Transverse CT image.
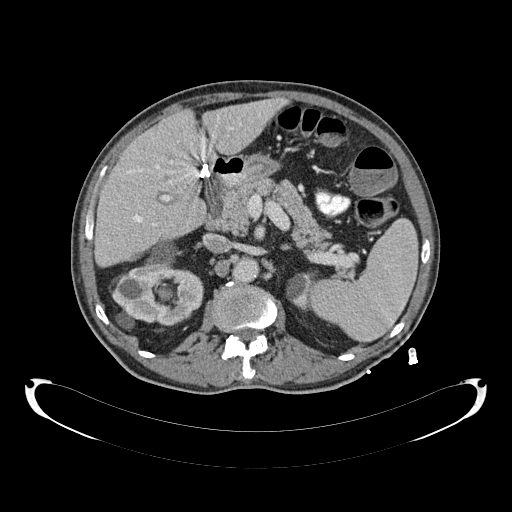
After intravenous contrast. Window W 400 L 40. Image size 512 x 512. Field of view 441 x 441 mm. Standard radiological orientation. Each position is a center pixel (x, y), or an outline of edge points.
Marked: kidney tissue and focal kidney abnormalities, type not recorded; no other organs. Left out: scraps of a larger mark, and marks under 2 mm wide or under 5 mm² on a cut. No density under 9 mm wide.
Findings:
Right kidney tissue: outline (157, 264) (171, 264) (174, 270) (189, 272) (193, 274) (202, 285) (203, 296) (200, 306) (193, 311) (187, 319) (181, 322) (164, 325) (159, 322) (143, 322) (134, 319) (132, 316) (123, 310) (113, 298) (115, 286) (118, 280) (123, 275) (130, 270) (140, 266) (146, 267). Left kidney tissue: outline (302, 272) (308, 272) (311, 276) (309, 310) (306, 312) (302, 312) (304, 310) (303, 310) (299, 310) (290, 302) (290, 300) (295, 300) (303, 292) (307, 286) (308, 283) (307, 278); the slice crosses its upper pole.
20 mm lesion of the right kidney, posterolateral part, at center (125, 321); average density 5 HU, close to water in density. 22 mm lesion of the right kidney, lateral part, outline (128, 278) (137, 279) (138, 282) (141, 285) (143, 293) (140, 299) (135, 300) (128, 299) (118, 291) (118, 287) (122, 281); about 10 HU inside, close to water in density, hypodense to the adjacent parenchyma (105 HU). 34 mm lesion of the right kidney, anterior part, outline (159, 239) (169, 239) (172, 240) (175, 243) (177, 248) (177, 254) (173, 264) (158, 264) (143, 267) (144, 261) (150, 256) (153, 244); average density 15 HU, near water density, lower than the kidney tissue beside it (about 90 HU). 26 mm lesion of the left kidney, outline (297, 273) (301, 273) (306, 276) (308, 284) (306, 289) (296, 300) (291, 300) (289, 301) (285, 295) (285, 286) (290, 278); about 10 HU inside, near water density, hypodense to the adjacent parenchyma (75 HU).